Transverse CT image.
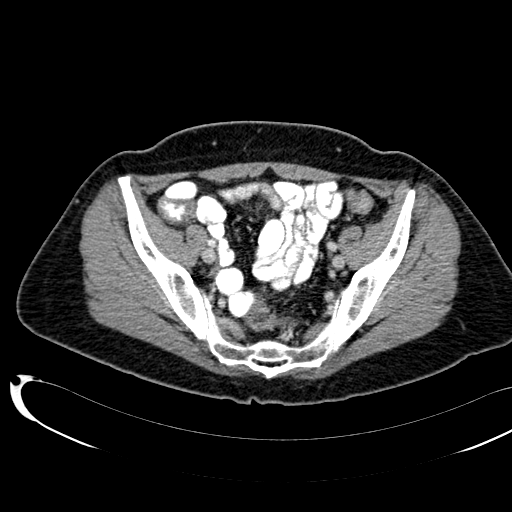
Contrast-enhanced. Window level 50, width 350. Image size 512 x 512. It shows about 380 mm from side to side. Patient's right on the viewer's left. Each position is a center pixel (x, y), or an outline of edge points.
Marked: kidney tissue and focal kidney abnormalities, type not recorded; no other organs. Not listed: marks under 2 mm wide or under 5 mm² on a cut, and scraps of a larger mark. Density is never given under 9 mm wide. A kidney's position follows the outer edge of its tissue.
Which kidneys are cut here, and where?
The slice lies below the level of the kidneys, by about 10 cm; no kidney tissue is cut.
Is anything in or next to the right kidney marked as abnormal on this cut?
No.
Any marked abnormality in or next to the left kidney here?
No.